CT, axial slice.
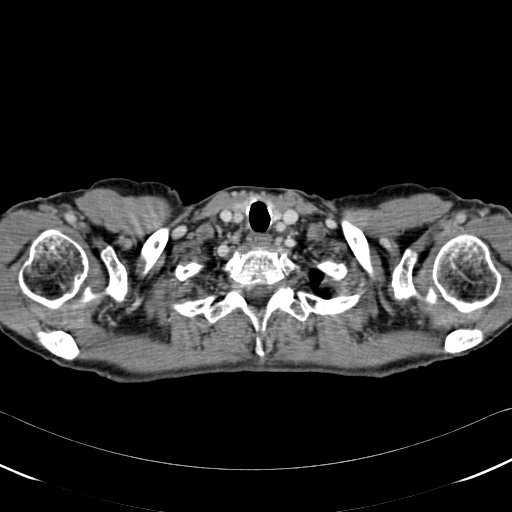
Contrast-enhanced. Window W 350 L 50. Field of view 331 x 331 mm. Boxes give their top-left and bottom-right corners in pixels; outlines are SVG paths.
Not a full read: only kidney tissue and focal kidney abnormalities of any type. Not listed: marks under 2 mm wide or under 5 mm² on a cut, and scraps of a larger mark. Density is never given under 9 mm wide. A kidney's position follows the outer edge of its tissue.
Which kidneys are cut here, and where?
This slice is about 24 cm above the level of the kidneys and shows no kidney.
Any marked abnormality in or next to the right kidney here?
No.
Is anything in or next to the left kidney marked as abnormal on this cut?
No.